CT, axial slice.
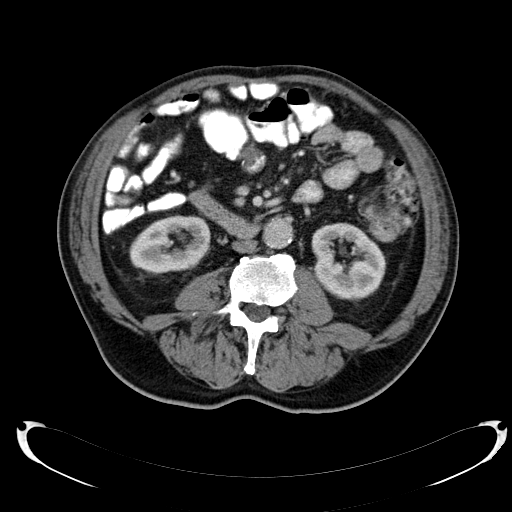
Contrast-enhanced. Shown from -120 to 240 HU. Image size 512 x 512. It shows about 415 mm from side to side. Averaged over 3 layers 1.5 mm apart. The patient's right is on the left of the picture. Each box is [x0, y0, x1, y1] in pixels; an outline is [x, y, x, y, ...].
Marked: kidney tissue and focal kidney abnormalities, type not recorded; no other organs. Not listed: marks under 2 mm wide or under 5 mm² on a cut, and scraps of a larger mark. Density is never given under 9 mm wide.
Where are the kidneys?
Right kidney tissue: outline [171, 216, 199, 218, 204, 223, 206, 222, 207, 226, 210, 229, 210, 245, 205, 254, 194, 265, 180, 270, 167, 272, 150, 272, 135, 266, 130, 255, 132, 245, 135, 240, 142, 232, 152, 224], at the level of its lower pole. Left kidney tissue: outline [336, 223, 347, 223, 348, 225, 359, 228, 366, 234, 366, 236, 371, 241, 373, 241, 379, 247, 382, 254, 384, 255, 385, 273, 382, 277, 381, 283, 378, 289, 373, 294, 365, 297, 364, 299, 341, 299, 340, 297, 333, 295, 331, 292, 324, 289, 317, 279, 315, 273, 317, 258, 312, 248, 313, 234, 323, 226, 335, 225].
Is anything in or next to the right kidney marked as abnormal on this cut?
No. No focal lesion is recorded in the right kidney on this cut.
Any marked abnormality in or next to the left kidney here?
None to list on this cut.